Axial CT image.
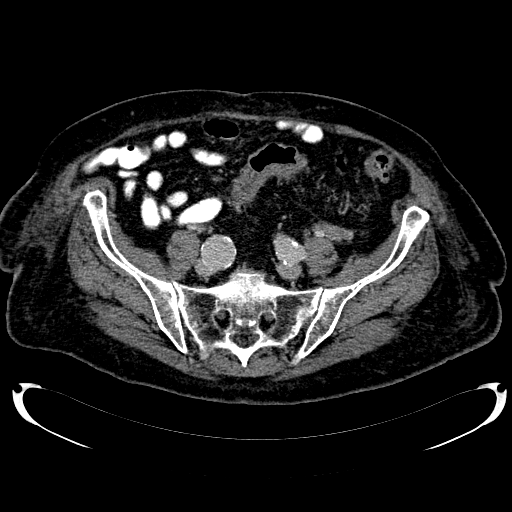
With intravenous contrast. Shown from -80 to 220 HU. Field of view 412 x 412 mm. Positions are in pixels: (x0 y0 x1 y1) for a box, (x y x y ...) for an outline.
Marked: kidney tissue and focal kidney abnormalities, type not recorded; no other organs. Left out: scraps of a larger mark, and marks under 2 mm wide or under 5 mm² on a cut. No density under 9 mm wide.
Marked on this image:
The slice lies below the level of the kidneys, by about 7 cm; no kidney tissue is cut.